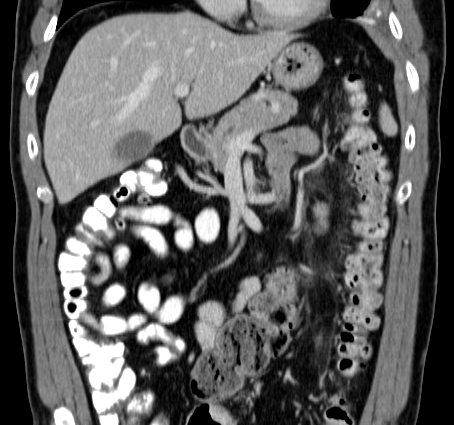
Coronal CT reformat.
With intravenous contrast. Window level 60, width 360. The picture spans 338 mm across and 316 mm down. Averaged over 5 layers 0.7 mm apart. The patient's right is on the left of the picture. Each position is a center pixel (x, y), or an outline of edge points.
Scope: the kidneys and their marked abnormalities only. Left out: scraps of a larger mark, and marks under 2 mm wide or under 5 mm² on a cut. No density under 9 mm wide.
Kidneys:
The right kidney is not seen on this cut. On the left, this cut meets only the lesion; it joins the kidney tissue on other slices.
[{"finding": "lesion", "kidney": "left", "size": "23 x 15 mm", "density": "attenuation near 70 HU", "location": "outline (317, 202) (324, 203) (329, 206) (329, 215) (324, 219) (329, 223) (329, 227) (325, 232) (315, 232) (313, 227) (317, 220) (317, 217) (315, 215) (315, 206)"}]